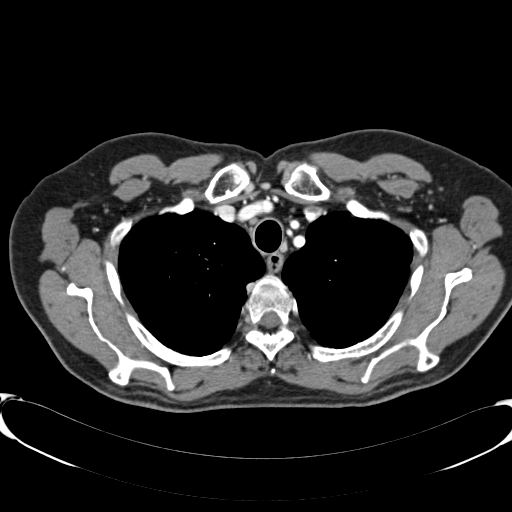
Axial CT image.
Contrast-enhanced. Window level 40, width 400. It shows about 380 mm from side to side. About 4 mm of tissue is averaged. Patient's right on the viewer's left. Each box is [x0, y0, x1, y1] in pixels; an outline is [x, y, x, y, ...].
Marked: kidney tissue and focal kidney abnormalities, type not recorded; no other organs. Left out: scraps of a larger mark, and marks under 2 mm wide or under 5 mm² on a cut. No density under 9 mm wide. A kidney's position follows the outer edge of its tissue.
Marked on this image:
This slice is roughly 26 cm above the level of the kidneys and shows no kidney.